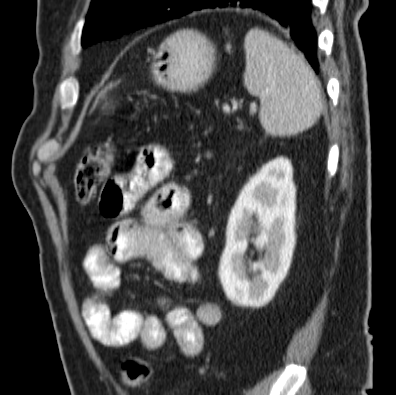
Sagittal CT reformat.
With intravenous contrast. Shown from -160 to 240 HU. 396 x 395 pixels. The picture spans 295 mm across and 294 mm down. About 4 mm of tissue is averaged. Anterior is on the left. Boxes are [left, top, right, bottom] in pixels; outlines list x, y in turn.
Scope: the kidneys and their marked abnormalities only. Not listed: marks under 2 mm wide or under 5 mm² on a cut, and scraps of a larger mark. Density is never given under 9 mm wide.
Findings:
The left renal parenchyma is at [218, 155, 298, 310].
Left renal abnormality, at [219, 268, 225, 274]; smaller than 5 mm in this plane.